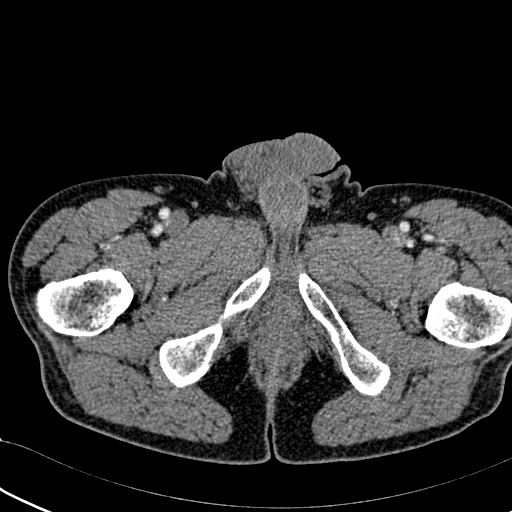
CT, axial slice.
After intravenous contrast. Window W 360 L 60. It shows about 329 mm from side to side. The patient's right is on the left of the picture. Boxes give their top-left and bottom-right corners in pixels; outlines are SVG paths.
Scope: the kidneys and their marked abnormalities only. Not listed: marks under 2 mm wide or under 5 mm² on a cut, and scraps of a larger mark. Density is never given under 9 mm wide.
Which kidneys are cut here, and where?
No kidney is on this slice, which lies roughly 23 cm below the level of the kidney.
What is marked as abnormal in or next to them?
None.